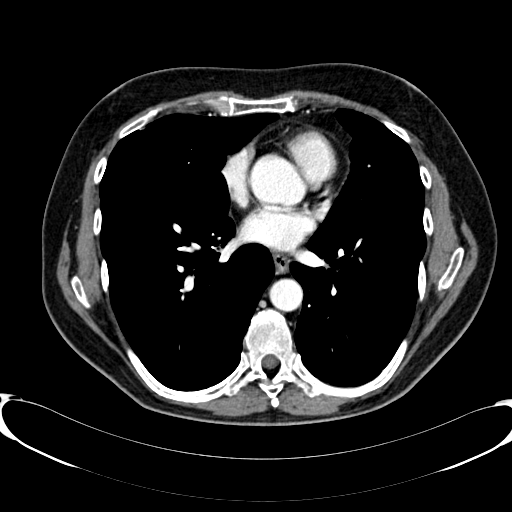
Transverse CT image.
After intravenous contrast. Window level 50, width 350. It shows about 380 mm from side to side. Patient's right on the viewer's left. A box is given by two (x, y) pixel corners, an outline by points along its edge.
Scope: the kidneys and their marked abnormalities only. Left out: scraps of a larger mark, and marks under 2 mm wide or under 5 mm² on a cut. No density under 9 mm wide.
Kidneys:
The slice lies above the level of the kidneys, by about 15 cm; no kidney tissue is cut.